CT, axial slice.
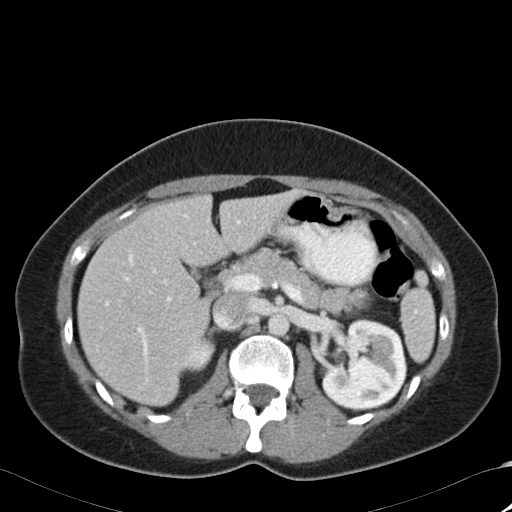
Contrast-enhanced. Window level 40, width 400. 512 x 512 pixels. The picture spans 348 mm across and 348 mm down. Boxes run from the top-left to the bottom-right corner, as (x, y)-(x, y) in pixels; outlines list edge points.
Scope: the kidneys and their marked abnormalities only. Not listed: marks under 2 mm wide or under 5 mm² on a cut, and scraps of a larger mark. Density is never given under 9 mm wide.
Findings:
Right kidney (189, 340)-(215, 372), at the level of its upper third. The left renal parenchyma is at (321, 319)-(408, 410); the slice crosses its middle third.
No focal abnormality is marked in either kidney on this image.